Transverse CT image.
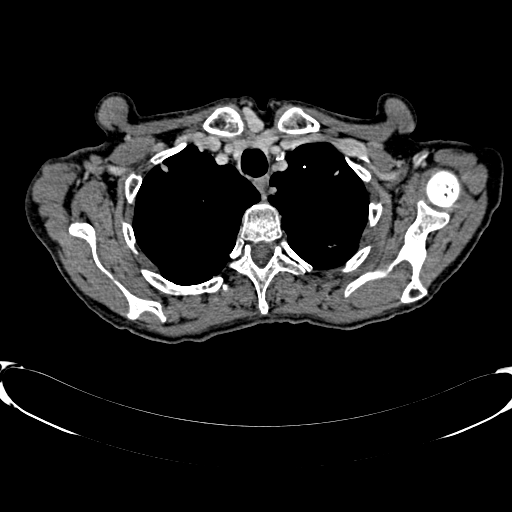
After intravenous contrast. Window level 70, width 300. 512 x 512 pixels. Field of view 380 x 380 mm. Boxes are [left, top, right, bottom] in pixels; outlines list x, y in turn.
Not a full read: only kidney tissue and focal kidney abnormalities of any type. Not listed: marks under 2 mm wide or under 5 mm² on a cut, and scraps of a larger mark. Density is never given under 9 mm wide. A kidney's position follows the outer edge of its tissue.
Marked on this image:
This slice is about 20 cm above the level of the kidneys and shows no kidney.